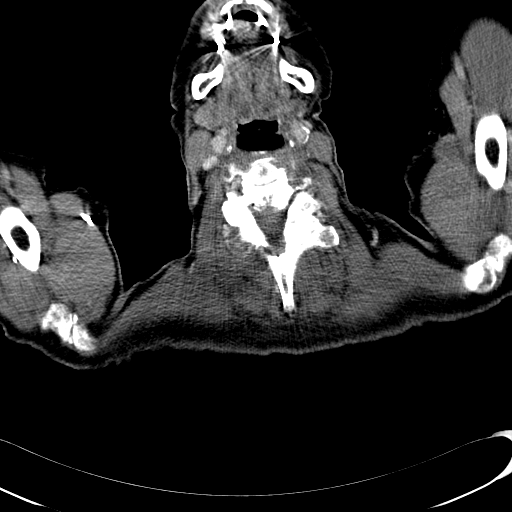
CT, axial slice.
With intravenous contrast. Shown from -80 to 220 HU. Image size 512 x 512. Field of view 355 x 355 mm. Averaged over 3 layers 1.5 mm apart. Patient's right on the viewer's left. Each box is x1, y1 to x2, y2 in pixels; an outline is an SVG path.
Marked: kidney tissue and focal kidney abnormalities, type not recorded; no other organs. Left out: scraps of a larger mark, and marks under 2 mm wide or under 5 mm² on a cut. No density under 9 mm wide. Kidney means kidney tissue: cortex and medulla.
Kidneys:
No kidney is on this slice, which lies about 28 cm above the level of the kidneys.